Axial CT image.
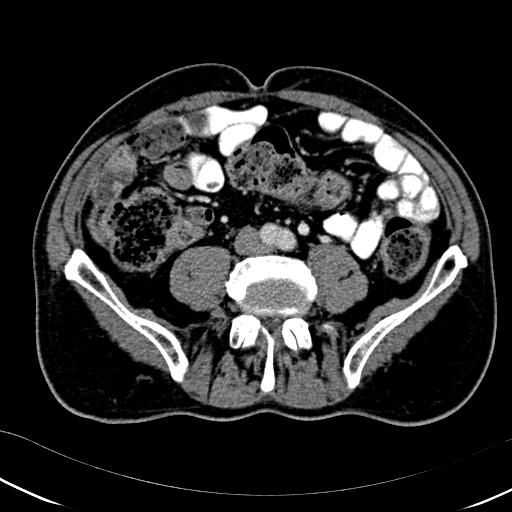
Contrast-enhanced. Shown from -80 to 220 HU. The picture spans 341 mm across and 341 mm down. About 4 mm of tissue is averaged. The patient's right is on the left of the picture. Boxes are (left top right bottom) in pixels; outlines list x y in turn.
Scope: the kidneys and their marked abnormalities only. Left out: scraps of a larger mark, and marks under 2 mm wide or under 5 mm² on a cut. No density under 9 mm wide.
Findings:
This slice is roughly 4 cm below the level of the kidneys and shows no kidney.